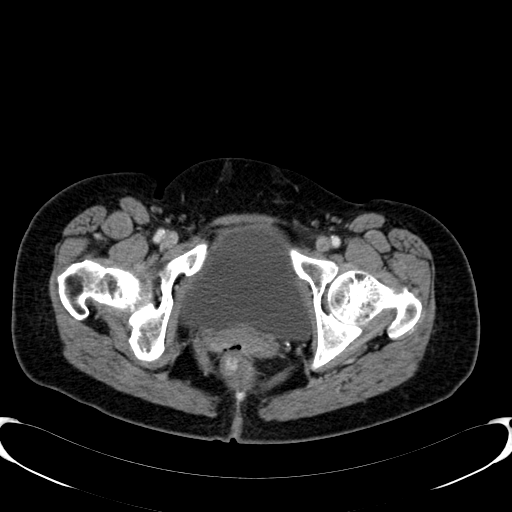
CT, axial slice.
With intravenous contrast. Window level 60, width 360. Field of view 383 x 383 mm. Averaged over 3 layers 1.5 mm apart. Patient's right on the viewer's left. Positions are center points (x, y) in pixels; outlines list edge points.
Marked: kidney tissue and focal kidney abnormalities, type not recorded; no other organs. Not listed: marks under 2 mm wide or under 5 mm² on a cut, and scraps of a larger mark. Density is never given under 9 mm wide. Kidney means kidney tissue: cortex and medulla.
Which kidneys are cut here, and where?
The slice lies below the level of the kidneys, by roughly 17 cm; no kidney tissue is cut.
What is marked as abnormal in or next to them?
None.